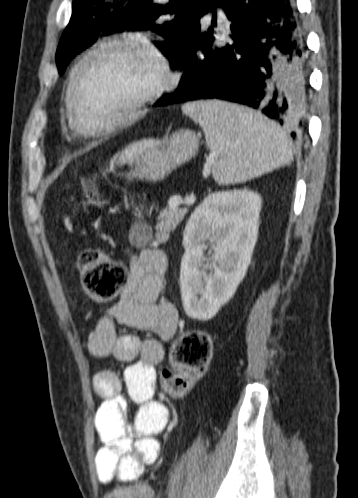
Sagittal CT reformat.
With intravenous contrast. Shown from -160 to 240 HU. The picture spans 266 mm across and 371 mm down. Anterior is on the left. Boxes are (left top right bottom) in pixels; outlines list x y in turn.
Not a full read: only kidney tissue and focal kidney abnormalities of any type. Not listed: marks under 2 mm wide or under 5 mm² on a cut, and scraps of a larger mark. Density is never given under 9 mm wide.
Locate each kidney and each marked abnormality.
The left renal parenchyma is at (178 187 264 323).
The left kidney shows no marked lesion here.